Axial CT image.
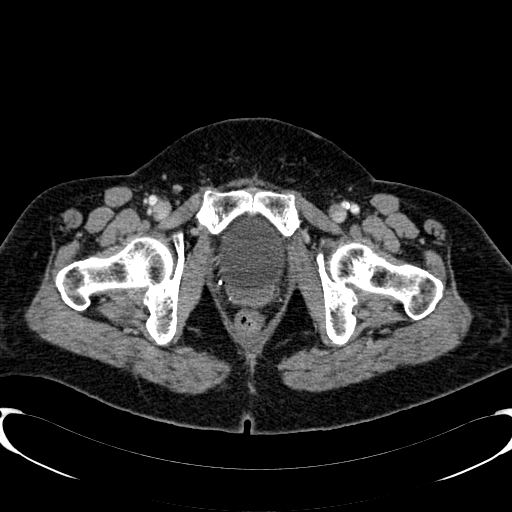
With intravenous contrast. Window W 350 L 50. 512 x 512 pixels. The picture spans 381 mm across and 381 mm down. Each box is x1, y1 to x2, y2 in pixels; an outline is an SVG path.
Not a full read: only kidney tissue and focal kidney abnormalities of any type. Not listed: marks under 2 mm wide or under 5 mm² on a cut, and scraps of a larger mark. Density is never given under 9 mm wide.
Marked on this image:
The slice lies below the level of the kidneys, by about 18 cm; no kidney tissue is cut.